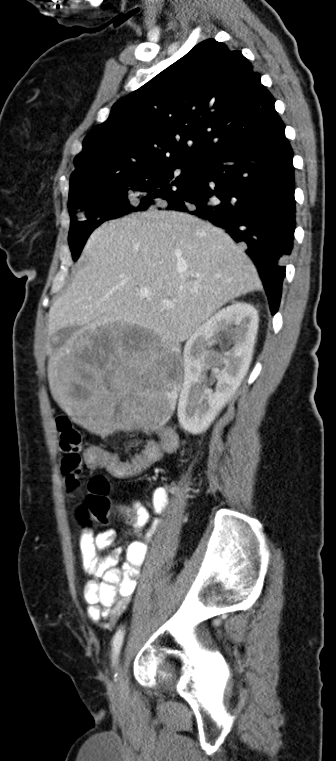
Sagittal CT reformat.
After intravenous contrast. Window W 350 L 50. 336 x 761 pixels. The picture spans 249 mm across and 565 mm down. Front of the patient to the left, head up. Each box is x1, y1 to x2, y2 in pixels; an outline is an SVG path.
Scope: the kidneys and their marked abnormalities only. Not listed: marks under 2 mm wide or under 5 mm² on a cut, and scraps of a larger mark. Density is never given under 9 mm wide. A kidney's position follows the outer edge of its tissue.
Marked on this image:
The right renal parenchyma is at x1=176 y1=299 x2=261 y2=437.
Right renal focal lesion, at x1=191 y1=337 x2=212 y2=357; only its edge is cut here.